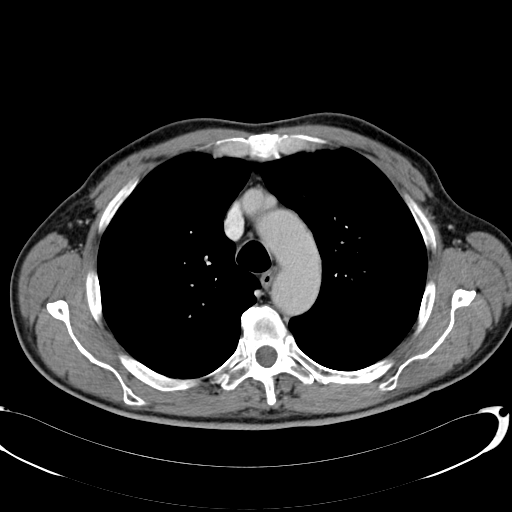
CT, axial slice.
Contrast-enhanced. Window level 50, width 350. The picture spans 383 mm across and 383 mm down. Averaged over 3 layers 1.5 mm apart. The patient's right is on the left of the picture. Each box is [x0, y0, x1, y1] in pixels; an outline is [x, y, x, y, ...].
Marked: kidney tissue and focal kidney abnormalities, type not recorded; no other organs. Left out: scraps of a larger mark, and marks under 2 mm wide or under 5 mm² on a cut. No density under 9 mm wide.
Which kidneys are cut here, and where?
This slice is roughly 23 cm above the level of the kidneys and shows no kidney.
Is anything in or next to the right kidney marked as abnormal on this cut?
No.
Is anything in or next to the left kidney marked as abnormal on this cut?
No.